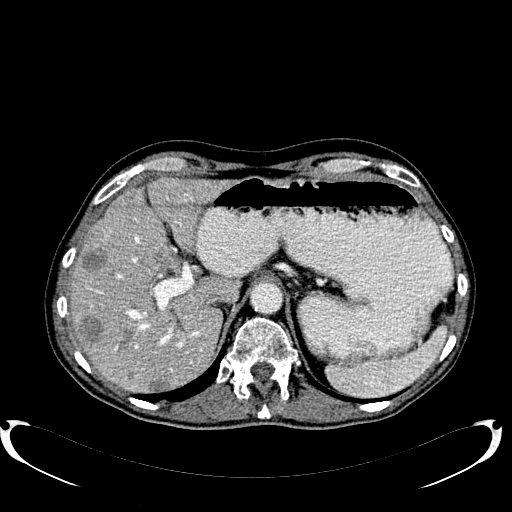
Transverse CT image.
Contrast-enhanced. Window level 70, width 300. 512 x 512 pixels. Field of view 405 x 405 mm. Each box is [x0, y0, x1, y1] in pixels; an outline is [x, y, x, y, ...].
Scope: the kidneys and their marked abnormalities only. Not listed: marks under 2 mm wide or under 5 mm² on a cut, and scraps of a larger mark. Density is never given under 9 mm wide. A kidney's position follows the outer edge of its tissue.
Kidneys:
The slice lies above the level of the kidney, by about 3 cm; no kidney tissue is cut.